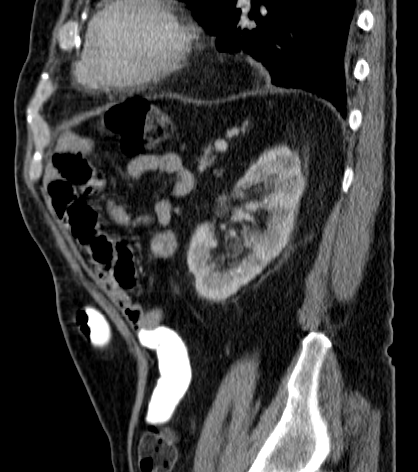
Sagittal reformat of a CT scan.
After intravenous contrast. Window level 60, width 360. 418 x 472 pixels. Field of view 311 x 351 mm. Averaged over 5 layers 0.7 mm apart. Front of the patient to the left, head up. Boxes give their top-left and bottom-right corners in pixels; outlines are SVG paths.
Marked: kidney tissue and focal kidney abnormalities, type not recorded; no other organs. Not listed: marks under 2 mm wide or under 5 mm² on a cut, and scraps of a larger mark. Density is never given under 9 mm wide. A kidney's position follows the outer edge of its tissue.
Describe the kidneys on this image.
Left kidney tissue: x1=185 y1=143 x2=307 y2=303.
No focal abnormality is recorded in the left kidney on this cut.